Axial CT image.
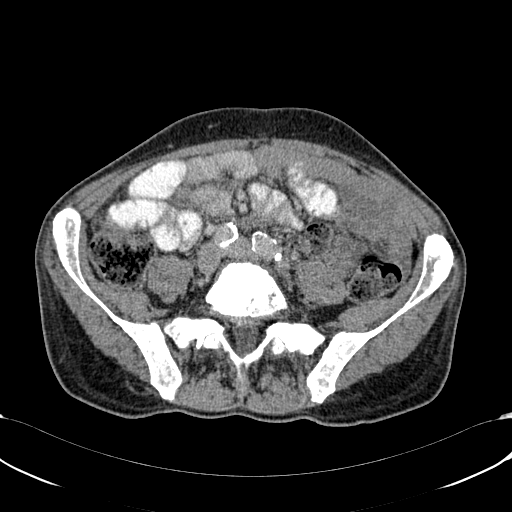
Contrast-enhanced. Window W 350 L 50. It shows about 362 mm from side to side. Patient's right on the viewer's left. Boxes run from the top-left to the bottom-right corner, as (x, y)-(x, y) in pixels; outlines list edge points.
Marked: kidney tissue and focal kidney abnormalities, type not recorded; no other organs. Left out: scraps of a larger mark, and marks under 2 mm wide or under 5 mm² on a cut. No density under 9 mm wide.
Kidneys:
The slice lies below the level of the kidneys, by roughly 4 cm; no kidney tissue is cut.